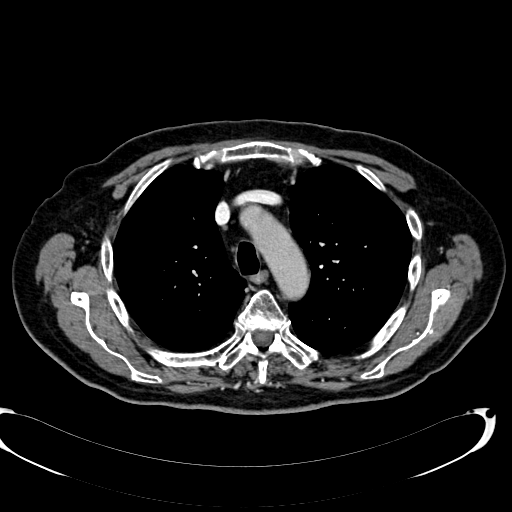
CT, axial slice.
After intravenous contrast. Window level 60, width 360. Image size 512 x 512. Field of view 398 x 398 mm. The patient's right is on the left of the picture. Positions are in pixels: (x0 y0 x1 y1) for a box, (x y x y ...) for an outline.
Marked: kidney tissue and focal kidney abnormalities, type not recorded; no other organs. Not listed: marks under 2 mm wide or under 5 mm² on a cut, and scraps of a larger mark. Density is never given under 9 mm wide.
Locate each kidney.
The slice lies above the level of the kidneys, by roughly 19 cm; no kidney tissue is cut.
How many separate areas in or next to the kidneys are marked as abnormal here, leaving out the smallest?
None.